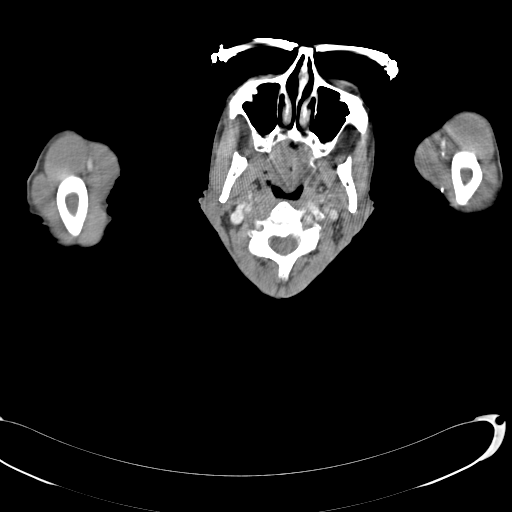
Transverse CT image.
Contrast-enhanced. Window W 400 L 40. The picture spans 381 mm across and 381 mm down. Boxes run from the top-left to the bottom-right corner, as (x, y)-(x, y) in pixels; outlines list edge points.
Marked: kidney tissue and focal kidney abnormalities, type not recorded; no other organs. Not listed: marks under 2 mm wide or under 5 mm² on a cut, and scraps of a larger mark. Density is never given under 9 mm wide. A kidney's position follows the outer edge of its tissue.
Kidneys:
No kidney is on this slice, which lies about 41 cm above the level of the kidney.